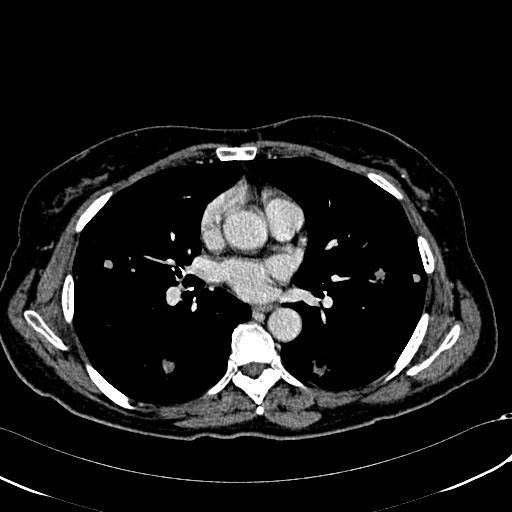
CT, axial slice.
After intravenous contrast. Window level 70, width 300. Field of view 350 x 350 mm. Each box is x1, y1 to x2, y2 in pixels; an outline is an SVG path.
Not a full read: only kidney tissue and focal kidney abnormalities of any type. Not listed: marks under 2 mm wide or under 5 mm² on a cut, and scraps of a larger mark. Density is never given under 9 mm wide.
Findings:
This slice is about 14 cm above the level of the kidneys and shows no kidney.